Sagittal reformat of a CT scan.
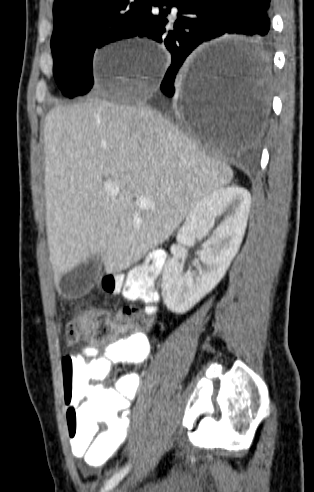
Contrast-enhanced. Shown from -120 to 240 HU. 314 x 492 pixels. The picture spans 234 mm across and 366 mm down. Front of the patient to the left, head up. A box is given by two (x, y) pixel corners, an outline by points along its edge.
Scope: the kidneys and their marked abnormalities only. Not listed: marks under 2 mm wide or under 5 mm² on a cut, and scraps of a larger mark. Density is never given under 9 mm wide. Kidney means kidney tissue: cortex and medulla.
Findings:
Right kidney tissue: outline (231, 185) (247, 190) (251, 197) (251, 206) (248, 215) (249, 219) (247, 221) (247, 226) (243, 235) (242, 242) (238, 250) (236, 251) (228, 268) (217, 284) (184, 314) (180, 315) (172, 312) (166, 306) (163, 300) (162, 276) (167, 260) (171, 258) (178, 250) (181, 249) (178, 245) (178, 232) (182, 228) (181, 226) (185, 224) (184, 222) (191, 212) (192, 208) (196, 207) (203, 198) (214, 193) (222, 187) (229, 187).
The right kidney shows no marked focal abnormality here.